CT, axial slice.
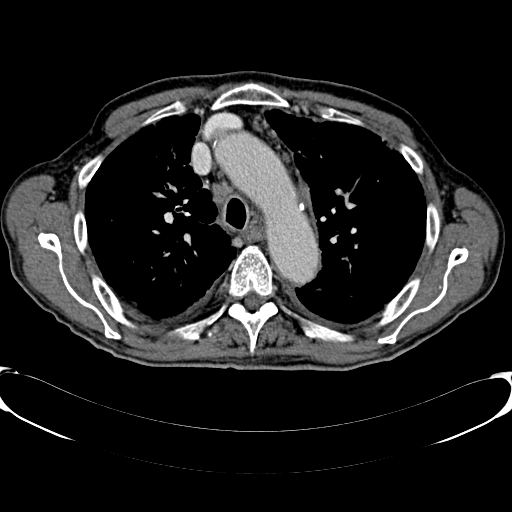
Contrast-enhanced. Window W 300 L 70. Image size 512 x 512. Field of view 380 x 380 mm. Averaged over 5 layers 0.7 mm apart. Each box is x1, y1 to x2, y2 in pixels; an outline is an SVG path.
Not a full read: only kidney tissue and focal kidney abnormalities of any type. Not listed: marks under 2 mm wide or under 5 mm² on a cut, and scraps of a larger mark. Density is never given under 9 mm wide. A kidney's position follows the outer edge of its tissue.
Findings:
This slice is about 19 cm above the level of the kidneys and shows no kidney.